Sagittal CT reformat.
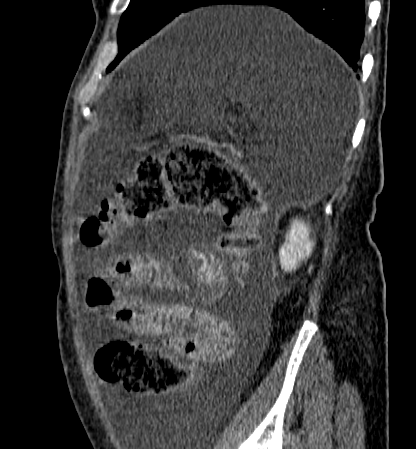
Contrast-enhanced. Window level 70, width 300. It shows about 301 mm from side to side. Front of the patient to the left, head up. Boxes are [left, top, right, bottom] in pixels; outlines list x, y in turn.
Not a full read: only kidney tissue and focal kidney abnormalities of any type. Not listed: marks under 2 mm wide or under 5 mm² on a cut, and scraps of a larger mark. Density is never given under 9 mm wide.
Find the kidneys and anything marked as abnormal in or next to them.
Left kidney tissue: [278, 217, 315, 271].
No focal abnormality is marked in the left kidney on this image.